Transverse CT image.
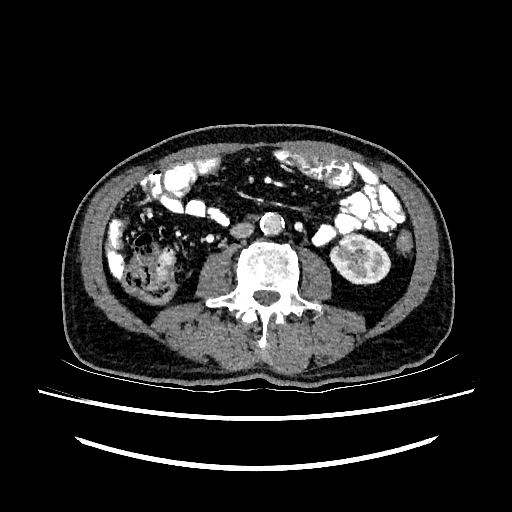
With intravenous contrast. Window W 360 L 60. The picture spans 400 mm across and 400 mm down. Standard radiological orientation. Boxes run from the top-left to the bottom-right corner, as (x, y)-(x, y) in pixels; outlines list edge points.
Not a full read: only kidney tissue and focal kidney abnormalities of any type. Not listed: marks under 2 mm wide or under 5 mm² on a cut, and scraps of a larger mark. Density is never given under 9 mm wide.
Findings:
The right kidney is not seen on this cut. Left kidney (329, 233)-(393, 286), cut through its lower third.
No abnormality is recorded in the left kidney on this cut.